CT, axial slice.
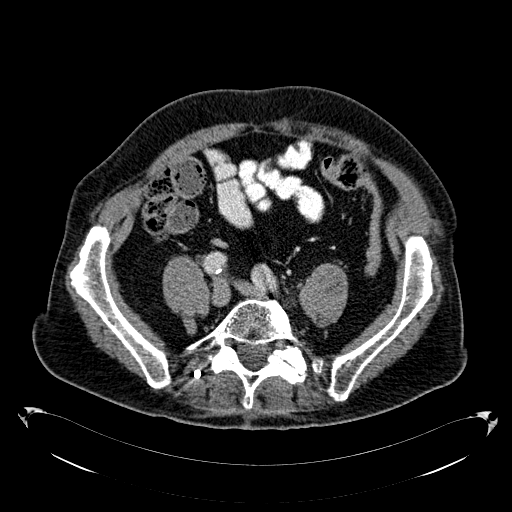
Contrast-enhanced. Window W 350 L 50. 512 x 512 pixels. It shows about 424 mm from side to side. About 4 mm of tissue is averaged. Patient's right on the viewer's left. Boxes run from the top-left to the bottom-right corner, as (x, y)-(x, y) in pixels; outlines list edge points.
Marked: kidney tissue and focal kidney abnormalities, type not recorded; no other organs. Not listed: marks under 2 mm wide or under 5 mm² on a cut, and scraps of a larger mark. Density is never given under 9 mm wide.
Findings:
No kidney is on this slice, which lies roughly 6 cm below the level of the kidney.